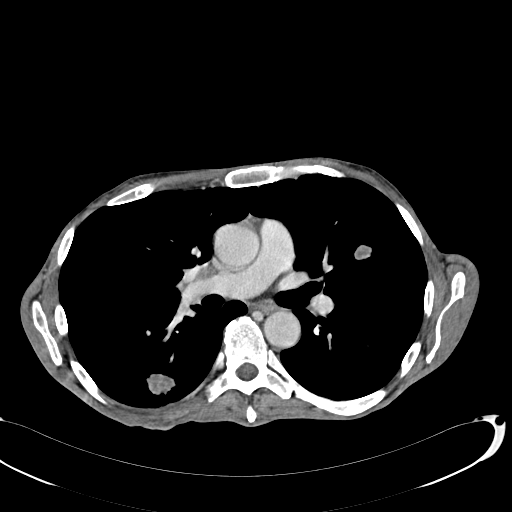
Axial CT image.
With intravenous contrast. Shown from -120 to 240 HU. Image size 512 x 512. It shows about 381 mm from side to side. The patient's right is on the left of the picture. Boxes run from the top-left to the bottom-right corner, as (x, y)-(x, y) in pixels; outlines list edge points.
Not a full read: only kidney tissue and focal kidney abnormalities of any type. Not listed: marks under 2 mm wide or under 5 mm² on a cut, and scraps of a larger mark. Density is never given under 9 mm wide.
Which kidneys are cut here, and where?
This slice is roughly 20 cm above the level of the kidney and shows no kidney.
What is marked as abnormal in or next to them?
None.